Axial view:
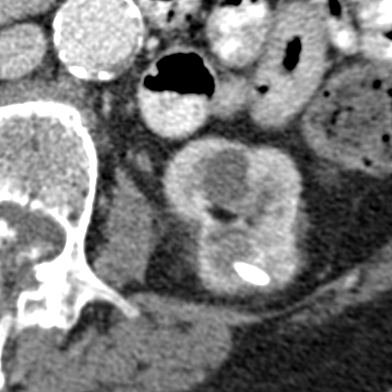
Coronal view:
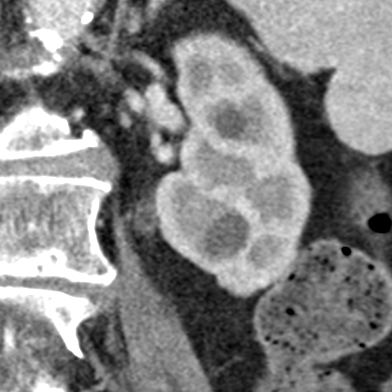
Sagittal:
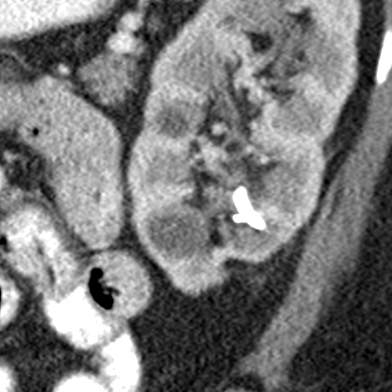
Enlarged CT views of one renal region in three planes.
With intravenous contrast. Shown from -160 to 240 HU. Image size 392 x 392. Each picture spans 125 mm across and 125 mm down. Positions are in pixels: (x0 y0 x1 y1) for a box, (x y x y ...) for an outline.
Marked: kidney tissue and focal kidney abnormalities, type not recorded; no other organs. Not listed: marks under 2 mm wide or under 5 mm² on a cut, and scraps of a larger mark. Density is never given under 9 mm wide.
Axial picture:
The left renal parenchyma is at (162 134 305 297); the slice crosses its lower third.
Focal abnormality of the left kidney, anterior part, 18 by 14 mm, outline (226 148 236 150 245 158 244 194 241 200 236 203 220 205 208 192 201 168 204 159 207 156); attenuation near 15 HU, close to water in density, darker than the nearby kidney tissue (about 110 HU).
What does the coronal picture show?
The left renal parenchyma is at (151 31 314 299).
The left kidney has a focal abnormality of 18 by 14 mm, lower third, outline (227 213 237 213 244 217 244 242 239 256 235 259 222 261 210 261 204 259 200 254 200 245 206 227 215 218).
The left kidney has a focal abnormality of 12 by 10 mm, middle third, outline (223 108 235 108 244 113 247 117 248 125 246 129 246 138 243 141 226 140 221 137 216 131 215 113).
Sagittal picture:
The left renal parenchyma is at (123 0 363 296) (partly outside the picture).
- The left kidney has a focal abnormality of 23 by 16 mm, anterior lower third, outline (161 215 182 215 200 221 201 228 206 232 203 246 211 255 208 257 193 257 175 261 166 261 163 259 152 248 148 234 149 218).
- The left kidney has a focal abnormality of 12 by 9 mm, anterior middle third, outline (163 108 177 108 183 112 188 123 188 132 186 137 184 138 172 138 167 136 159 130 155 121 155 116).
- Focal abnormality of the left kidney, at (222 13 237 25); under 5 mm on this cut.
- Left renal focal abnormality, at (265 0 295 7); partly outside the picture.
Axial (199 146 248 207), coronal (198 211 246 263) and sagittal (146 213 213 263) show the same focal abnormality: left kidney, anterior lower third, 14 mm wide, 20 mm deep and 15 mm tall on these cuts.